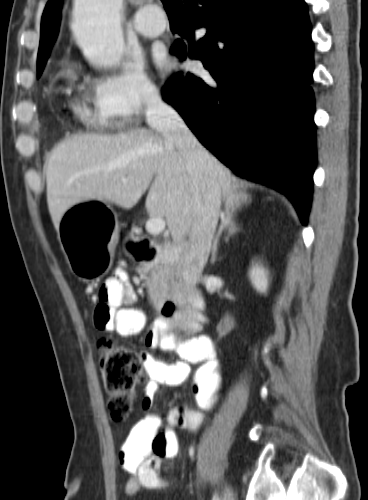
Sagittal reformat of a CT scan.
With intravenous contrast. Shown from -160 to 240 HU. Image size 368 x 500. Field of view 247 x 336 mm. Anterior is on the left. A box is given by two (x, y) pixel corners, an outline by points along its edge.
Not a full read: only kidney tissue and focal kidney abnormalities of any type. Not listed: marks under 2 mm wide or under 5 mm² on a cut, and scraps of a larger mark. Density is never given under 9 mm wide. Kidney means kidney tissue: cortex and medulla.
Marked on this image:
Right kidney tissue: (248, 260)-(270, 295).